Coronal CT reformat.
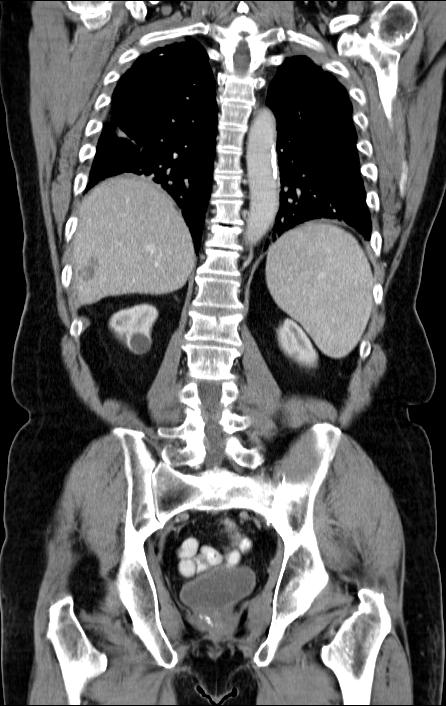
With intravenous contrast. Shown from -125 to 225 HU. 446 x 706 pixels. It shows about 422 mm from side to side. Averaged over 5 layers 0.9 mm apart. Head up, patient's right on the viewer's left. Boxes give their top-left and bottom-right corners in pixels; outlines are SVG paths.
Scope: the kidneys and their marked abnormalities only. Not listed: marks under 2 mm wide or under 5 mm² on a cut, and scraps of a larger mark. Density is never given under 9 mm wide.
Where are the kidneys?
Right kidney tissue: outline M143 303H149L155 307L157 310V318L151 329L150 337L139 332H134L131 335L129 340L131 346L130 349L125 342L122 339H120L113 330L111 326V319L113 315L121 309L131 308Z. The left renal parenchyma is at x1=275 y1=317 x2=320 y2=368.
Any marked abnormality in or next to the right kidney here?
Yes. 24 mm lesion of the right kidney, medial part, at x1=128 y1=331 x2=152 y2=355; average density 10 HU, darker than the nearby kidney tissue (about 120 HU).
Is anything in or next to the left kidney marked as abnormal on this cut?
No. The left kidney shows no marked lesion here.